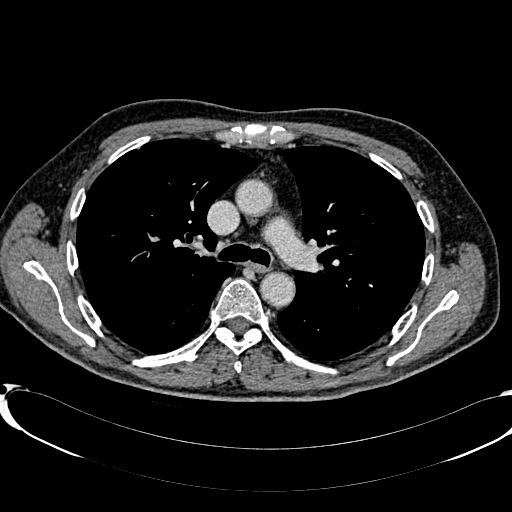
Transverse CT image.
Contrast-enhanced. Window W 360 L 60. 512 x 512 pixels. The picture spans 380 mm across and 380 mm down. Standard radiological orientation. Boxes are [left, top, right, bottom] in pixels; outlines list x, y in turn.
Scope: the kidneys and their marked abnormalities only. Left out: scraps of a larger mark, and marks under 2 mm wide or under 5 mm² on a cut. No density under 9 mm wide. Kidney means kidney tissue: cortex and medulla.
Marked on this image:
The slice lies above the level of the kidney, by roughly 21 cm; no kidney tissue is cut.